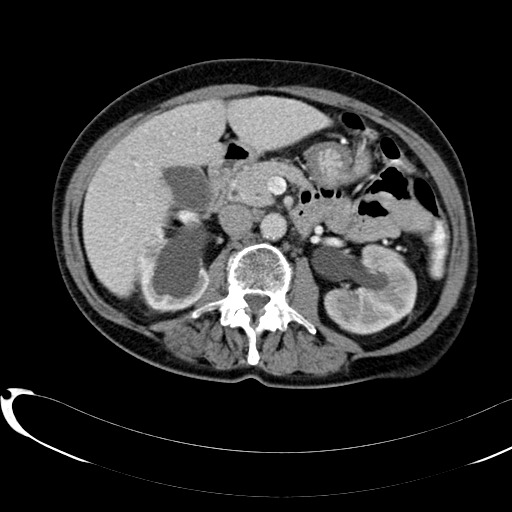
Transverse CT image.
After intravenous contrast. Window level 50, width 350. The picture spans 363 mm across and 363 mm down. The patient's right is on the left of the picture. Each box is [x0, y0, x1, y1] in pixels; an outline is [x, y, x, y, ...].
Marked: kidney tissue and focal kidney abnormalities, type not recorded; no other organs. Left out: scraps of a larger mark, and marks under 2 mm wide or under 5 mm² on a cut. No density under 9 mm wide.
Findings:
The right renal parenchyma is at [137, 228, 210, 313]. Left kidney tissue: [322, 243, 419, 336], cut through its interpolar region.
No lesion is recorded in either kidney on this cut.